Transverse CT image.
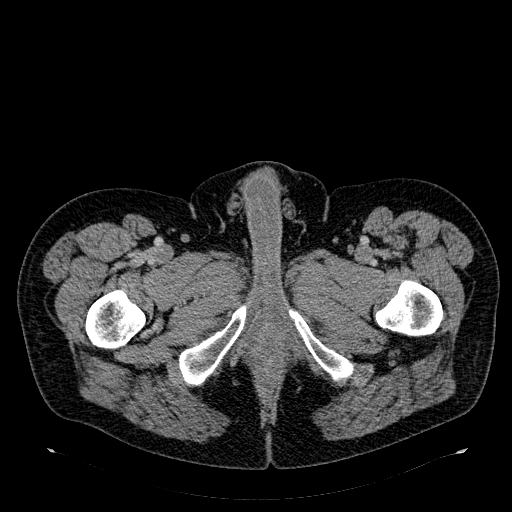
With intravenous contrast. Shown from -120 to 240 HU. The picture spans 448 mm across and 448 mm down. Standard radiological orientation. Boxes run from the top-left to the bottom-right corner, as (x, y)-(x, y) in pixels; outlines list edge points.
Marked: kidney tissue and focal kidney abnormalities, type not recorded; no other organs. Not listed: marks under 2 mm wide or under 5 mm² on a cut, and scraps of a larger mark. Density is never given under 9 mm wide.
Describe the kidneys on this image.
This slice is roughly 27 cm below the level of the kidneys and shows no kidney.